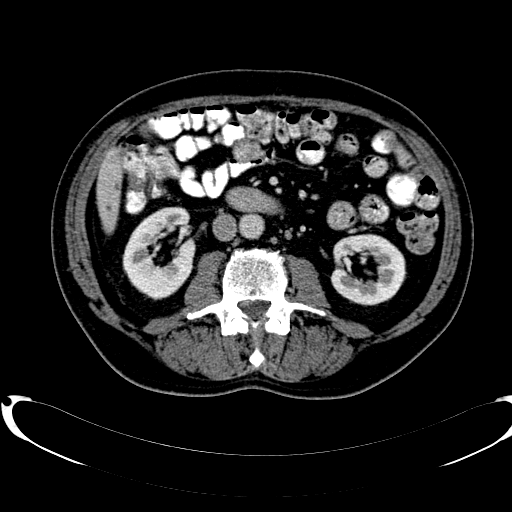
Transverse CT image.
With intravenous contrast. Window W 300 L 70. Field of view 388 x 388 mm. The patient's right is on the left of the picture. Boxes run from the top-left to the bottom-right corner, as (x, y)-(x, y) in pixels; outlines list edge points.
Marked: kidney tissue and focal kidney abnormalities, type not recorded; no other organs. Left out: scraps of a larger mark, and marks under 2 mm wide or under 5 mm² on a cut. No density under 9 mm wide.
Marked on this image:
Right kidney (122, 205)-(197, 302); the slice crosses its middle third. Left kidney (329, 233)-(407, 307); the slice crosses its middle third.
No focal abnormality is marked in either kidney on this image.